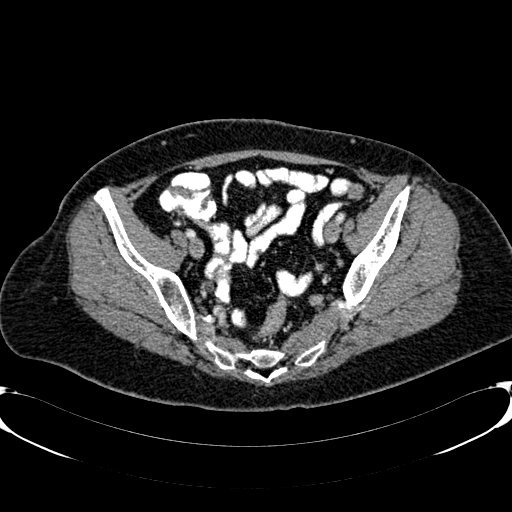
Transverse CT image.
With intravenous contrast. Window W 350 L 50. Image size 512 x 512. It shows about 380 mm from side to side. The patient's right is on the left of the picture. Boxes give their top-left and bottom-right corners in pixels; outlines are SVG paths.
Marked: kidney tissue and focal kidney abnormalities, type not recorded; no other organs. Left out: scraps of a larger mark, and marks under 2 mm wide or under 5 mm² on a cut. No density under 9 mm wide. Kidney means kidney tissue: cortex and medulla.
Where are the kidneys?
The slice lies below the level of the kidney, by about 9 cm; no kidney tissue is cut.
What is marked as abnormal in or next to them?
None.